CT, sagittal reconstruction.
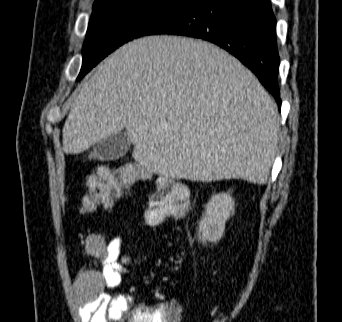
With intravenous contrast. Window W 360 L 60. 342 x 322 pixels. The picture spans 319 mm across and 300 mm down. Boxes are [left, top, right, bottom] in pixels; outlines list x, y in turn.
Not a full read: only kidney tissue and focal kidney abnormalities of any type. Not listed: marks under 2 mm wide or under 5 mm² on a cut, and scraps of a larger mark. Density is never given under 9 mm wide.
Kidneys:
Right kidney tissue: outline [214, 195, 228, 195, 232, 203, 233, 213, 232, 217, 226, 223, 223, 235, 216, 240, 207, 242, 202, 240, 198, 235, 201, 229, 201, 224, 204, 220, 205, 211, 208, 203].
No focal lesion is recorded in the right kidney on this cut.